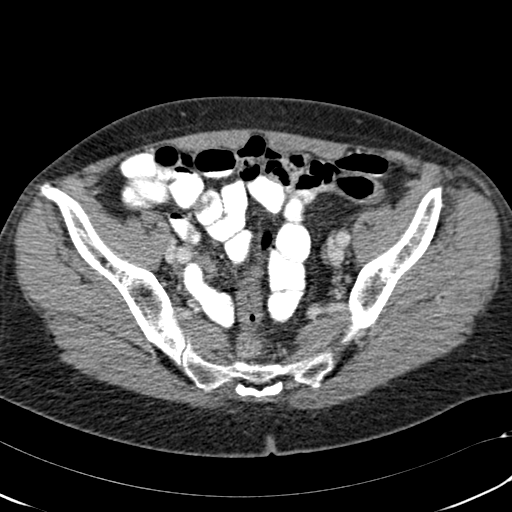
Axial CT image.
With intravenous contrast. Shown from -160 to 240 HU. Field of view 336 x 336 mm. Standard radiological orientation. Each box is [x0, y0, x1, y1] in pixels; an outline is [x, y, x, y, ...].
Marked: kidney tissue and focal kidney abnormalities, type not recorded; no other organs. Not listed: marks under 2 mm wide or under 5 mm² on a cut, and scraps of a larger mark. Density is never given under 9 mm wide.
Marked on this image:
No kidney is on this slice, which lies about 10 cm below the level of the kidneys.